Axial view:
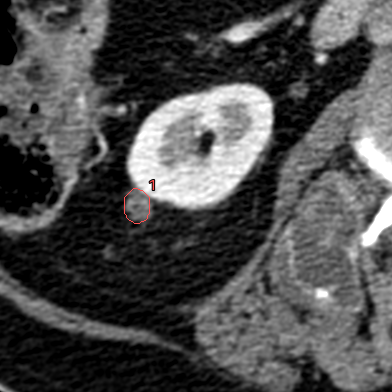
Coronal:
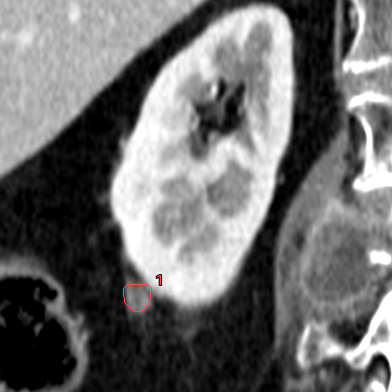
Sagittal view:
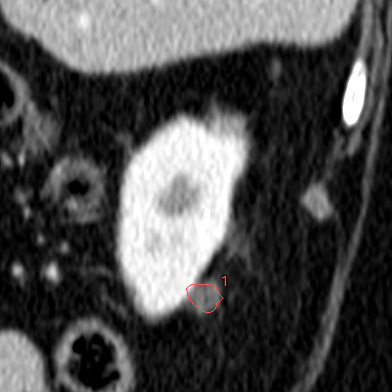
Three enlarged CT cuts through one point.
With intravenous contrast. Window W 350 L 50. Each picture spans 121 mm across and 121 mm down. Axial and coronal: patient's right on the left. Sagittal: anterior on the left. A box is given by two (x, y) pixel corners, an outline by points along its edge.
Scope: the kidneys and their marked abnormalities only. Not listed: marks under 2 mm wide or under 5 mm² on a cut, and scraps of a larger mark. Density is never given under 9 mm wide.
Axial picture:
Right kidney tissue: outline (231, 83) (248, 83) (251, 86) (262, 89) (267, 94) (272, 107) (272, 128) (270, 130) (269, 144) (262, 153) (262, 156) (249, 169) (237, 188) (226, 199) (211, 207) (204, 209) (182, 209) (180, 207) (161, 204) (147, 197) (133, 183) (128, 173) (128, 160) (131, 157) (136, 137) (149, 116) (169, 101) (209, 88) (227, 86), at the level of its lower third.
1. The right kidney has an abnormality of 1.0 x 0.7 cm, posterolateral part.
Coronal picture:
Right kidney tissue: outline (250, 4) (274, 5) (283, 12) (290, 26) (292, 59) (294, 64) (293, 84) (295, 87) (291, 134) (280, 162) (267, 216) (258, 230) (239, 271) (230, 282) (224, 294) (196, 310) (183, 310) (155, 295) (127, 258) (123, 250) (121, 231) (112, 217) (109, 186) (121, 161) (123, 141) (138, 114) (142, 101) (151, 89) (161, 69) (216, 19) (234, 9) (241, 9).
1. Abnormality of the right kidney, lateral lower third, 0.9 x 0.8 cm.
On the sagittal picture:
Right kidney tissue: outline (201, 115) (214, 121) (234, 122) (240, 137) (245, 143) (247, 158) (245, 167) (236, 184) (236, 192) (230, 208) (229, 230) (223, 238) (219, 250) (196, 282) (188, 289) (186, 301) (164, 315) (147, 315) (133, 296) (117, 261) (119, 250) (117, 224) (119, 204) (122, 197) (122, 185) (128, 173) (132, 156) (144, 147) (168, 122) (181, 117).
1. Abnormality of the right kidney, posterior lower third, 1.0 x 0.8 cm.
The abnormality at (124, 188)-(150, 224) (axial), (123, 284)-(152, 312) (coronal) and (186, 284)-(223, 313) (sagittal) is one and the same: right kidney, posterolateral lower third, 8 mm wide, 10 mm deep and 8 mm tall on these cuts.